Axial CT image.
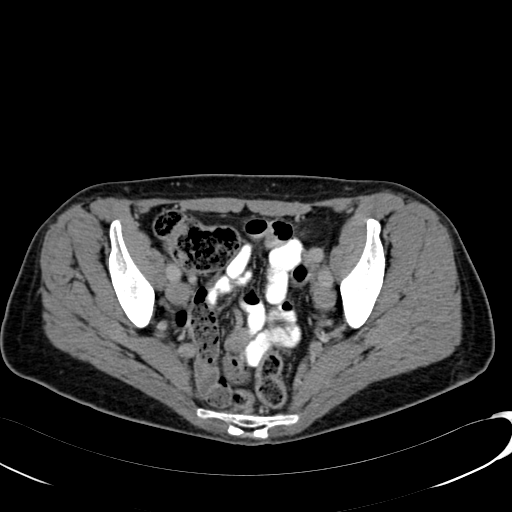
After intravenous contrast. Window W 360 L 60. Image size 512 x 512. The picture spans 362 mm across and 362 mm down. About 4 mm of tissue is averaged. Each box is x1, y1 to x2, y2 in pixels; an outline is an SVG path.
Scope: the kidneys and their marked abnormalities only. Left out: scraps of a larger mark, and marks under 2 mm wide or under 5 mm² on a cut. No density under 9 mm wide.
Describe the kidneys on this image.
This slice is about 14 cm below the level of the kidneys and shows no kidney.